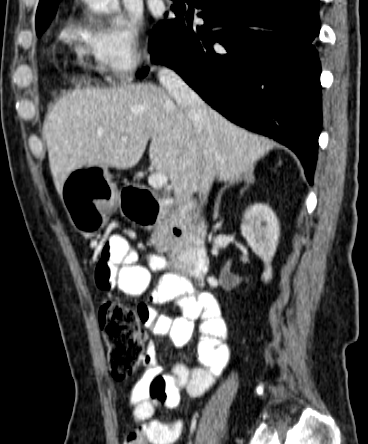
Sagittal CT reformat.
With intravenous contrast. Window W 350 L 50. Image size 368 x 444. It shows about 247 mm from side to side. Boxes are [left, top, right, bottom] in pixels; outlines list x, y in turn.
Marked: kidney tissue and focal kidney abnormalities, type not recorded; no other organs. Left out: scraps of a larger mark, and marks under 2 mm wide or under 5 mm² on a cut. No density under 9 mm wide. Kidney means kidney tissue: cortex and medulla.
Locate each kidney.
Right kidney tissue: [238, 201, 280, 263].
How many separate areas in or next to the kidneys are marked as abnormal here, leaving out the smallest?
One.
- Right renal focal lesion, at [260, 220, 267, 228]; smaller than 5 mm in this plane.